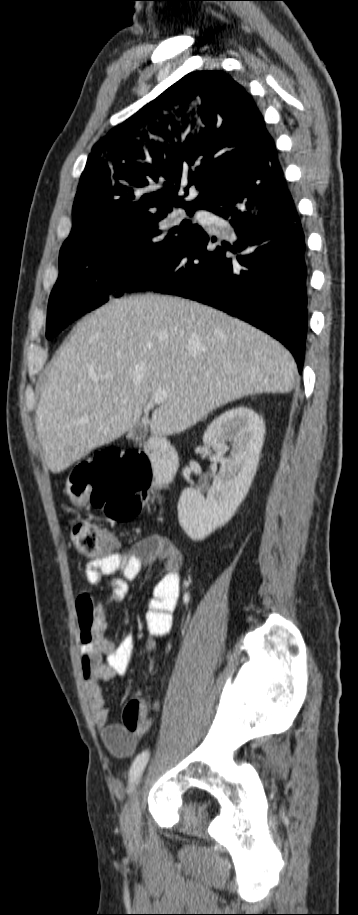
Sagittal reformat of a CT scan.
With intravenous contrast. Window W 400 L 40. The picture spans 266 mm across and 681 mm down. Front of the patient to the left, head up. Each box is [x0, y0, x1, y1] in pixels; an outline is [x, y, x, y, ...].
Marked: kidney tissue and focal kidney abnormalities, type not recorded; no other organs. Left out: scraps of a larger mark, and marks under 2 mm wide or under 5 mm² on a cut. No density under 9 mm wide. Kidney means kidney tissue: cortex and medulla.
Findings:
Right kidney [176, 403, 267, 542].
The right kidney shows no marked focal lesion here.